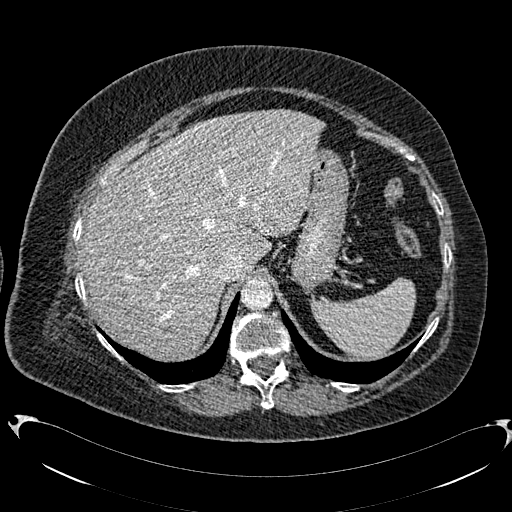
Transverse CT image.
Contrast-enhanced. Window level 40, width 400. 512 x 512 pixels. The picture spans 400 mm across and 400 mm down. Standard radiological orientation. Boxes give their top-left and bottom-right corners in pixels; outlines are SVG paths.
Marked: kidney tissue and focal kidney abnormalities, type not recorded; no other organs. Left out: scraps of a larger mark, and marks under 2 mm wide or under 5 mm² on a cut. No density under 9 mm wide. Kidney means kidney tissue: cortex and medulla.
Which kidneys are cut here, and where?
No kidney is on this slice, which lies about 3 cm above the level of the kidneys.
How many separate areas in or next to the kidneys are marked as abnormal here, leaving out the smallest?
None.